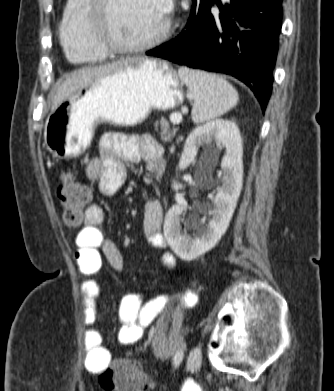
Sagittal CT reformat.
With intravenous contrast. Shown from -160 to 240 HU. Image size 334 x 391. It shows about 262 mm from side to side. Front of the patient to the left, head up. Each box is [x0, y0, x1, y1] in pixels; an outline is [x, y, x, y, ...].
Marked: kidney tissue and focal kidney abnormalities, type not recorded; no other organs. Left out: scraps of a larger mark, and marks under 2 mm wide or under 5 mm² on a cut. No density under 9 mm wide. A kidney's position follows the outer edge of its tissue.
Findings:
Left kidney tissue: outline [214, 119, 232, 119, 239, 127, 242, 138, 242, 167, 244, 169, 244, 176, 242, 178, 242, 188, 235, 210, 233, 212, 231, 222, 217, 245, 210, 249, 202, 257, 199, 257, 196, 260, 181, 260, 168, 245, 163, 230, 164, 219, 170, 207, 177, 204, 181, 207, 182, 228, 192, 237, 198, 234, 208, 224, 209, 219, 212, 216, 214, 196, 216, 194, 218, 186, 221, 184, 221, 178, 219, 173, 222, 171, 224, 151, 222, 148, 218, 147, 214, 143, 206, 144, 199, 148, 198, 153, 196, 155, 196, 161, 192, 165, 188, 165, 186, 168, 181, 169, 179, 168, 179, 163, 186, 138, 189, 136, 191, 131, 197, 126, 206, 124].
The left kidney shows no marked focal lesion here.